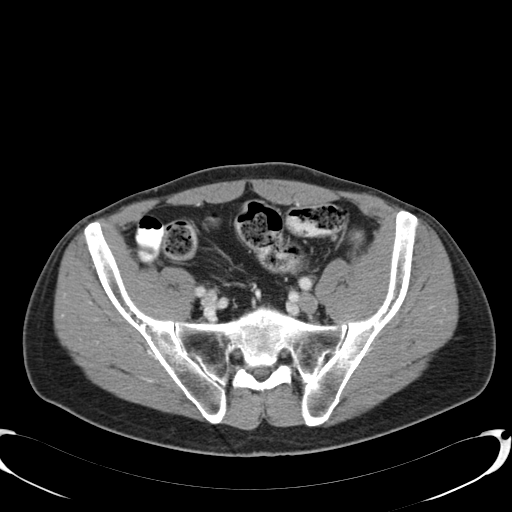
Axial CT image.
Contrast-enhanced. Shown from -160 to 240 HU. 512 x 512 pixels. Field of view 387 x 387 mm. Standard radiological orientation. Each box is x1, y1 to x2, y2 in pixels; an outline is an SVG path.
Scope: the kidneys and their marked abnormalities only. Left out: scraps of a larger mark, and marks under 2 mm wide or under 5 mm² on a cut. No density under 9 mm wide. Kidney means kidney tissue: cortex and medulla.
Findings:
This slice is about 14 cm below the level of the kidney and shows no kidney.